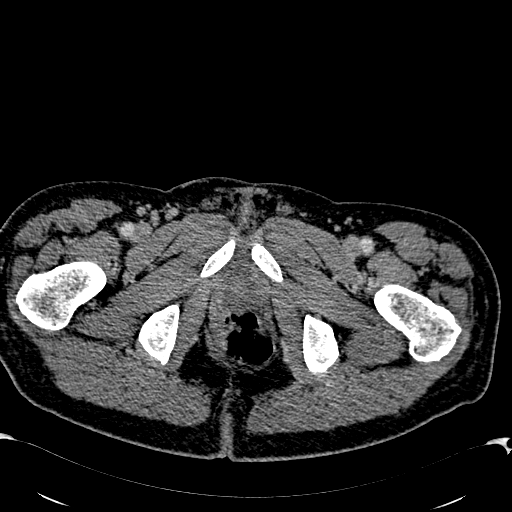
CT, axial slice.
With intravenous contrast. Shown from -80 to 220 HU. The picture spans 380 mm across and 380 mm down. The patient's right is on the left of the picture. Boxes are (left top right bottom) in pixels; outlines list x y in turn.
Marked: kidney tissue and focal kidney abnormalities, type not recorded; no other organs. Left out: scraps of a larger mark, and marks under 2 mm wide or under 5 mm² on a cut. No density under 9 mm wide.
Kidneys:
No kidney is on this slice, which lies about 14 cm below the level of the kidneys.